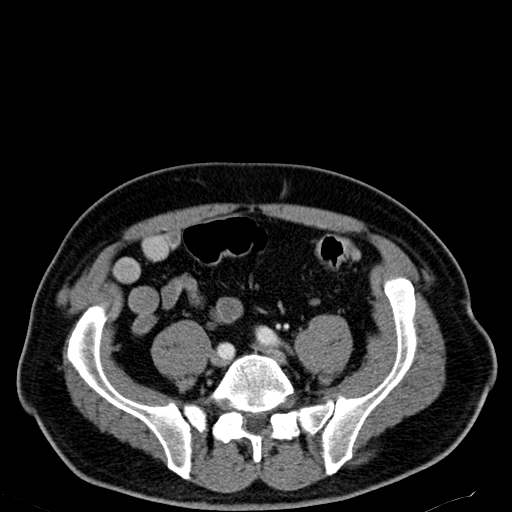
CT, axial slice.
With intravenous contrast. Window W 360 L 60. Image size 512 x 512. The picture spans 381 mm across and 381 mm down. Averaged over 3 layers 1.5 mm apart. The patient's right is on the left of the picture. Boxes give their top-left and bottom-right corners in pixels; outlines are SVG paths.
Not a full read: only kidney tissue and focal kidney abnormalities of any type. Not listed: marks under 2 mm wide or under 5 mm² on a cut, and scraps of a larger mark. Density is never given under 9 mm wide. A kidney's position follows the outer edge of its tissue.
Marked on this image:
The slice lies below the level of the kidneys, by roughly 8 cm; no kidney tissue is cut.